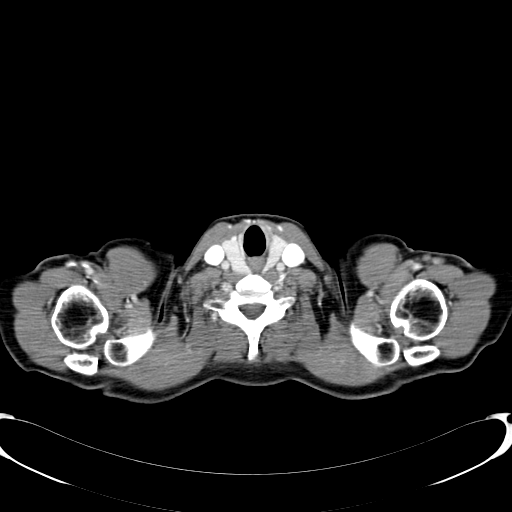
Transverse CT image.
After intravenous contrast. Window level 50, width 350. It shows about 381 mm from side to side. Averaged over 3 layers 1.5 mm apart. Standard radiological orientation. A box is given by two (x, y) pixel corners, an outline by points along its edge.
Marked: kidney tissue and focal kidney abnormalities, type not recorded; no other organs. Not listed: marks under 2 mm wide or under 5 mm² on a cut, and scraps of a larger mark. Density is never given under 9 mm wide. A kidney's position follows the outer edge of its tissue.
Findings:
No kidney is on this slice, which lies roughly 29 cm above the level of the kidneys.